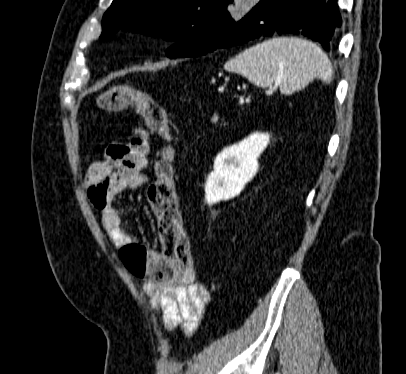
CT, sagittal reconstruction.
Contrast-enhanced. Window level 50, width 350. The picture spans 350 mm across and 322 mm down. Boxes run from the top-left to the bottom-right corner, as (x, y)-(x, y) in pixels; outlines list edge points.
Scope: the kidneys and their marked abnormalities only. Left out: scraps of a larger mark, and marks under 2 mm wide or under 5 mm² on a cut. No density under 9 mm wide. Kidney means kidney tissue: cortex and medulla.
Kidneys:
Left kidney (204, 130)-(271, 204).
No focal abnormality is marked in the left kidney on this image.